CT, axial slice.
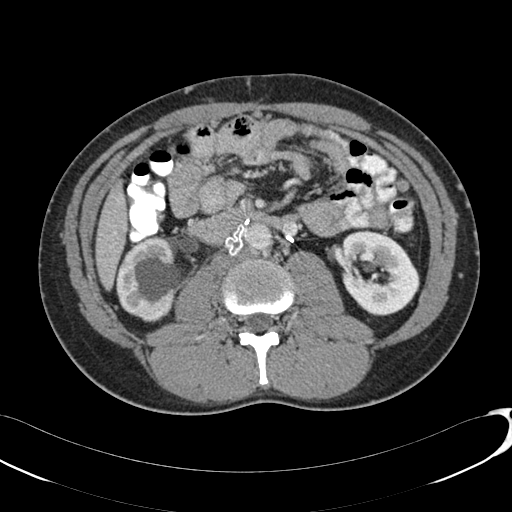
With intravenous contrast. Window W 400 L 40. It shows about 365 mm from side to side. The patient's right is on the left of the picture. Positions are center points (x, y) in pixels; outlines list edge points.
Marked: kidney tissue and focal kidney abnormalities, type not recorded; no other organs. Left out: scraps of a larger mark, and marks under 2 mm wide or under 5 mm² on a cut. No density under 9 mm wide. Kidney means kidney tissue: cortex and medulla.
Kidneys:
Right kidney tissue: outline (158, 238) (166, 240) (170, 246) (172, 252) (172, 266) (170, 264) (169, 266) (165, 266) (158, 261) (151, 260) (141, 264) (138, 267) (136, 277) (142, 289) (153, 296) (157, 296) (167, 289) (170, 290) (172, 286) (172, 290) (174, 293) (174, 302) (169, 312) (162, 318) (158, 320) (147, 321) (133, 315) (124, 309) (117, 294) (117, 276) (128, 253) (136, 245) (144, 243) (147, 239). Left kidney tissue: outline (358, 231) (372, 231) (373, 233) (382, 234) (383, 236) (390, 237) (407, 252) (412, 266) (415, 268) (418, 274) (418, 289) (414, 296) (411, 298) (410, 302) (406, 304) (403, 309) (389, 314) (370, 313) (369, 311) (363, 309) (361, 305) (356, 302) (355, 298) (346, 290) (344, 280) (342, 279) (342, 273) (344, 271) (354, 272) (356, 274) (354, 274) (354, 275) (359, 275) (366, 281) (382, 283) (383, 285) (387, 281) (387, 278) (389, 277) (389, 275) (382, 269) (382, 266) (374, 263) (374, 260) (371, 256) (375, 255) (373, 254) (352, 255) (346, 256) (356, 258) (355, 260) (346, 259) (344, 255) (345, 238) (353, 233) (357, 233).
No focal abnormality is marked in either kidney on this image.